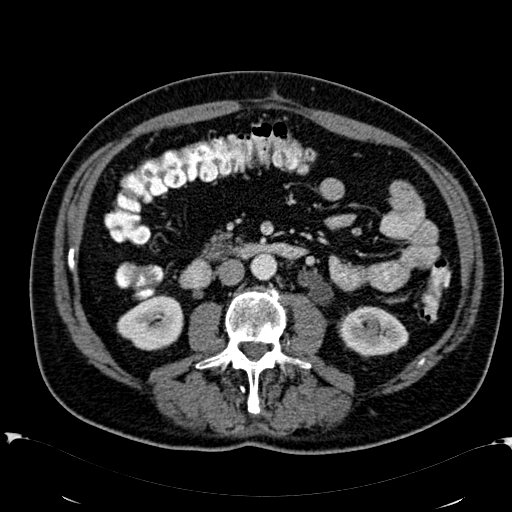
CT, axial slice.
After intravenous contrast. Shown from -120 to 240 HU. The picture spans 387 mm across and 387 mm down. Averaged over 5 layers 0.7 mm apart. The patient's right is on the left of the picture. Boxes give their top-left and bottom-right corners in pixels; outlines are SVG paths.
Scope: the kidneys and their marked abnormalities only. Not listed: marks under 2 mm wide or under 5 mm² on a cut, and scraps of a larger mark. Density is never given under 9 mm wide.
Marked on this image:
Right kidney tissue: x1=116 y1=295 x2=185 y2=352, at the level of its lower pole. Left kidney x1=339 y1=305 x2=410 y2=358, cut through its lower pole.
No focal abnormality is marked in either kidney on this image.